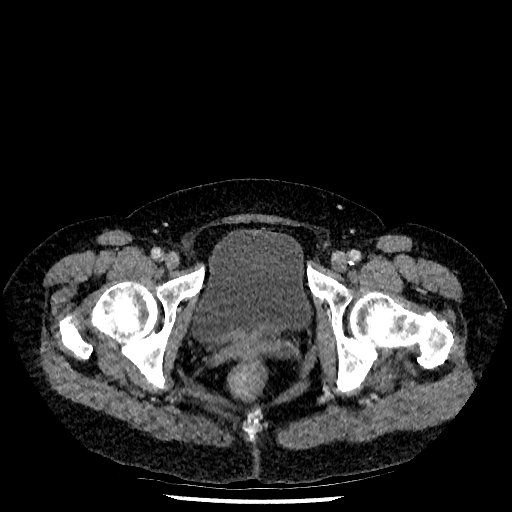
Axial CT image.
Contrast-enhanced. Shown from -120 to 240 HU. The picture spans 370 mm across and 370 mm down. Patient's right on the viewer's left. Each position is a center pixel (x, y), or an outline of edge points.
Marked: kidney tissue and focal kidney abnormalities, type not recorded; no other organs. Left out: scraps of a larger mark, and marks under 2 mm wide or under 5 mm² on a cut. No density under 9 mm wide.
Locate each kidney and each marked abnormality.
This slice is about 15 cm below the level of the kidneys and shows no kidney.